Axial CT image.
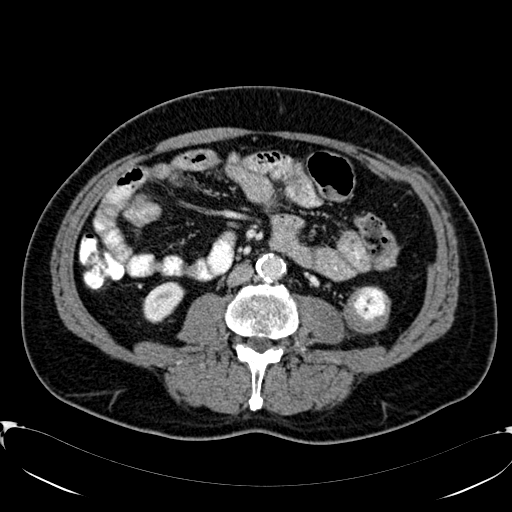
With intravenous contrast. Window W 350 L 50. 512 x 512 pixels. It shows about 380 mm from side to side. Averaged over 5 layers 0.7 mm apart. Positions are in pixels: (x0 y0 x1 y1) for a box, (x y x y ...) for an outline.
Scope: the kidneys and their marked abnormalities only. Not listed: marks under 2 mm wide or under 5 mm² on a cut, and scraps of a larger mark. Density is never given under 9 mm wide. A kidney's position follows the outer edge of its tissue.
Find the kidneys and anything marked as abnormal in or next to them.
The right renal parenchyma is at (143 281 185 323); the slice crosses its lower pole. The left kidney is not seen on this cut.
No abnormality is recorded in the right kidney on this cut.